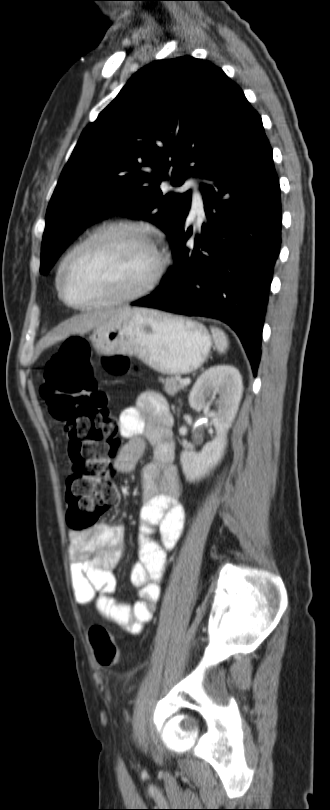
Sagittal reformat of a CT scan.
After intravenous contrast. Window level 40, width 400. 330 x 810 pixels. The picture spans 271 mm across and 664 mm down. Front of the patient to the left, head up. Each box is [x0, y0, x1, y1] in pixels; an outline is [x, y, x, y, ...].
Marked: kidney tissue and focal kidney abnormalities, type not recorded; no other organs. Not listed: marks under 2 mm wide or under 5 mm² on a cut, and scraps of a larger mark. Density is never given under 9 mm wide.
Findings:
The left renal parenchyma is at [179, 362, 244, 483].
No focal abnormality is marked in the left kidney on this image.